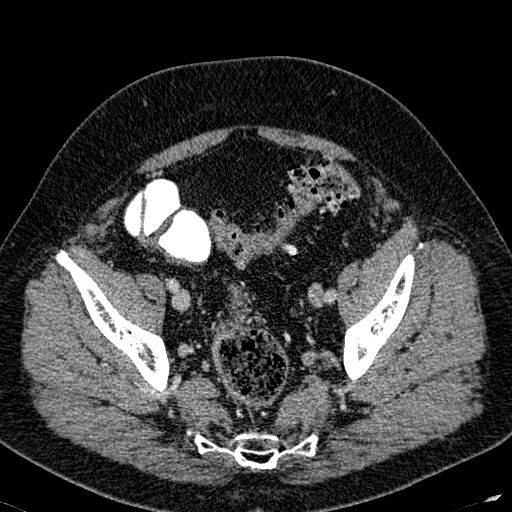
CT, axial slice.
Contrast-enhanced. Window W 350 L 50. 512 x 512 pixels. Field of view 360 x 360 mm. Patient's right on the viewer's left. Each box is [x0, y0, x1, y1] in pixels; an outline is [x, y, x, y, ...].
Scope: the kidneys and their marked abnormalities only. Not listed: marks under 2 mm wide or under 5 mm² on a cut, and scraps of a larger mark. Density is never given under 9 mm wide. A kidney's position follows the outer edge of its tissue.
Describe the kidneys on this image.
This slice is roughly 12 cm below the level of the kidneys and shows no kidney.